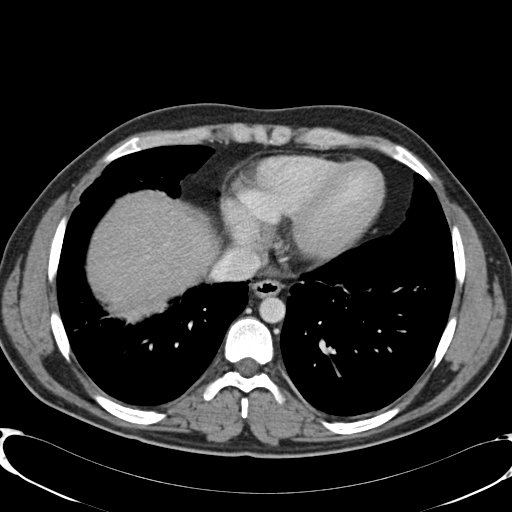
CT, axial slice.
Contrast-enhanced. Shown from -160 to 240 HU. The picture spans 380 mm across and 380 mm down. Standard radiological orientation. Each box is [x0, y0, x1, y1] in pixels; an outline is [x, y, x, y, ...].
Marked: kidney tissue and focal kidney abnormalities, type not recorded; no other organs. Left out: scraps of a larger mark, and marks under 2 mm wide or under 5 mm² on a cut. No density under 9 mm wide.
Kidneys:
The slice lies above the level of the kidneys, by roughly 7 cm; no kidney tissue is cut.